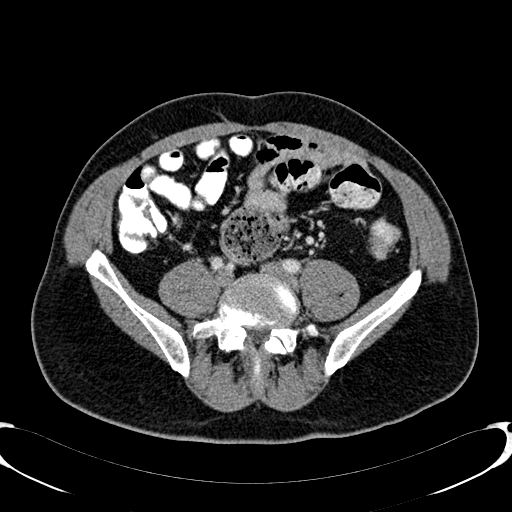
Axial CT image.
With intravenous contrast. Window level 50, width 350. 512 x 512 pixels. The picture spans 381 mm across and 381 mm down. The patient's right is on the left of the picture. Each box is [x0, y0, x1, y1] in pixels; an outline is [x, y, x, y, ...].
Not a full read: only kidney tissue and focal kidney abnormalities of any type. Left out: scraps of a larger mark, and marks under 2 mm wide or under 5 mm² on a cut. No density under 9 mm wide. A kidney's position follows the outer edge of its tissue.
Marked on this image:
No kidney is on this slice, which lies about 6 cm below the level of the kidneys.